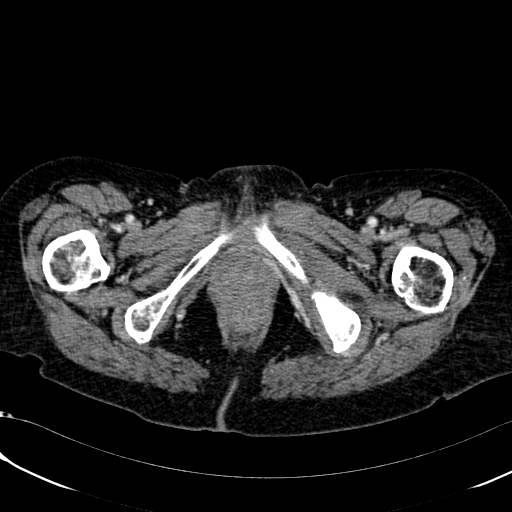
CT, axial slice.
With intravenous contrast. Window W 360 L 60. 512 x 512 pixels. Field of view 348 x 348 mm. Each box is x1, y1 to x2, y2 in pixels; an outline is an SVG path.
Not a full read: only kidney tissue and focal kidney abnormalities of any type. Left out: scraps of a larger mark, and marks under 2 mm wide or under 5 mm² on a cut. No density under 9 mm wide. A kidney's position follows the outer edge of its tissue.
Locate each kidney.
The slice lies below the level of the kidneys, by about 20 cm; no kidney tissue is cut.
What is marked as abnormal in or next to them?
None.